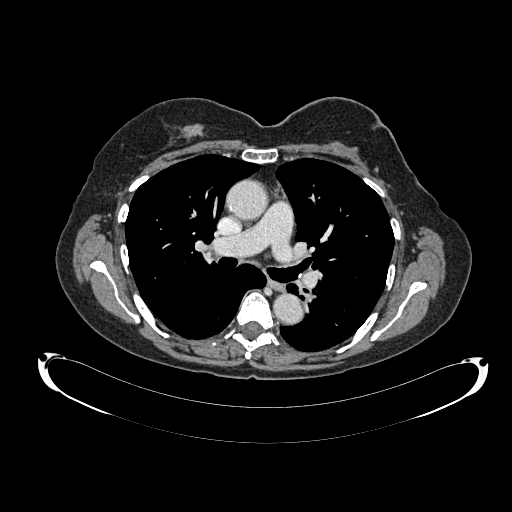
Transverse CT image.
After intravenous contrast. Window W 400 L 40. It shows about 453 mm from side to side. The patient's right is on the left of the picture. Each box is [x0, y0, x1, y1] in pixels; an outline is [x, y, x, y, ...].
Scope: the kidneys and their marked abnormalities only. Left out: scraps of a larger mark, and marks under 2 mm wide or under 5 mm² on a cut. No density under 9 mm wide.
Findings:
This slice is about 16 cm above the level of the kidneys and shows no kidney.